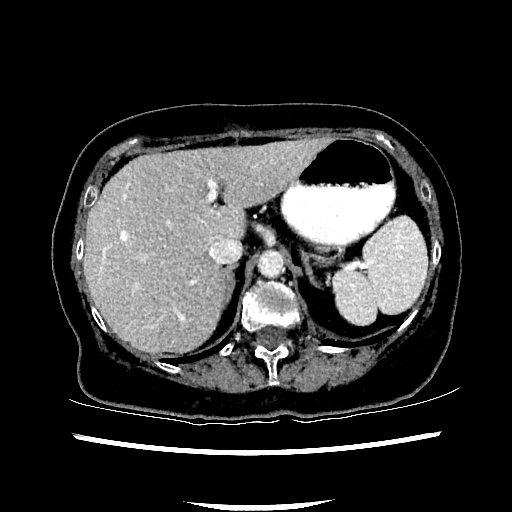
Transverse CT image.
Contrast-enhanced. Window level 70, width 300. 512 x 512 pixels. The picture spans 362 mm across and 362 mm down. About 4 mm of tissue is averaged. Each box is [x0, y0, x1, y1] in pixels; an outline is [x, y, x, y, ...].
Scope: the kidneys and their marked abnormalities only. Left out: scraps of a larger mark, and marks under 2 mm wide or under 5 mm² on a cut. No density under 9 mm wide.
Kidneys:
This slice is less than 3 cm above the level of the kidneys and shows no kidney.